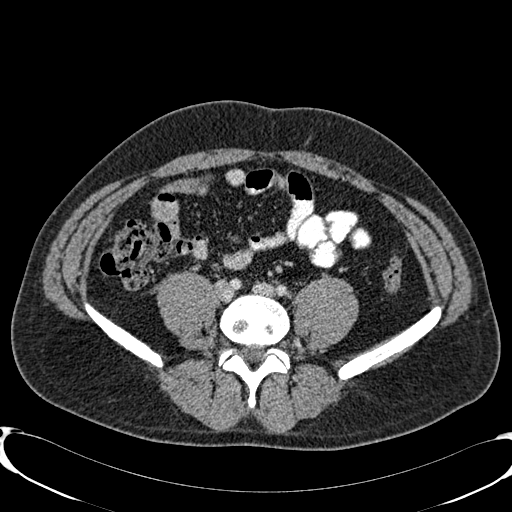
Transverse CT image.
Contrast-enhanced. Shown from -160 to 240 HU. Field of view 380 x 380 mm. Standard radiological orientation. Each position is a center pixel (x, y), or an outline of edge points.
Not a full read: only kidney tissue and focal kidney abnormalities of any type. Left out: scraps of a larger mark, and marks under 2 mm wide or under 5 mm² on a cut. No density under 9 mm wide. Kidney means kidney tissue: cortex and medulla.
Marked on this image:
The slice lies below the level of the kidneys, by about 8 cm; no kidney tissue is cut.